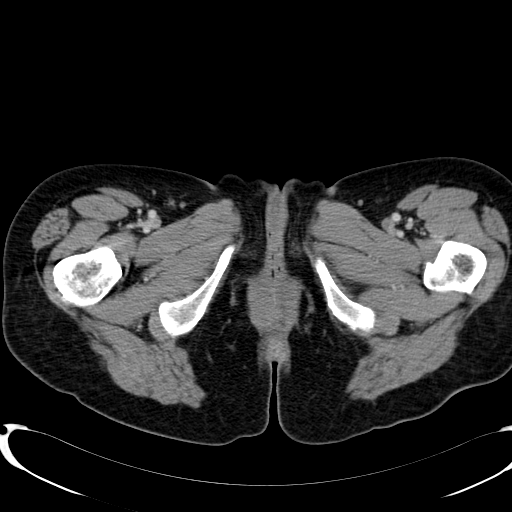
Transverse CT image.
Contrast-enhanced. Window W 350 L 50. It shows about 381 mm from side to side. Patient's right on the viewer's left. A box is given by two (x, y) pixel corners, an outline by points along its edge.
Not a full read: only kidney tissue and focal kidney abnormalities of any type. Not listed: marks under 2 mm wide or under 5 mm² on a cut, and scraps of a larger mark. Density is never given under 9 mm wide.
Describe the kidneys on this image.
No kidney is on this slice, which lies roughly 21 cm below the level of the kidneys.